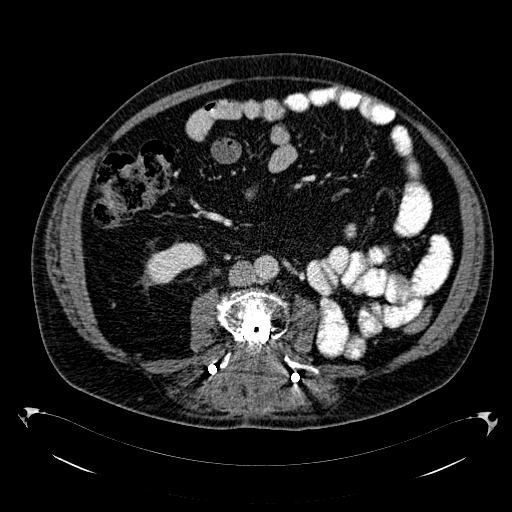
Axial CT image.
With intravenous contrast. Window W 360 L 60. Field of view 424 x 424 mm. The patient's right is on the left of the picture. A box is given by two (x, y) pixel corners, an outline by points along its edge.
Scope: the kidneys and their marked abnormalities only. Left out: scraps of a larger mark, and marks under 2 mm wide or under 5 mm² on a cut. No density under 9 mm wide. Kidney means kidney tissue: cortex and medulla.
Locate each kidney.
Right kidney tissue: outline (181, 243) (192, 243) (197, 245) (203, 251) (203, 260) (198, 265) (180, 272) (176, 278) (169, 283) (161, 283) (155, 280) (147, 271) (146, 267) (148, 262) (159, 252) (167, 250); the slice crosses its lower third. No left kidney on this image.
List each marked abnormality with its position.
The right kidney shows no marked focal lesion here.